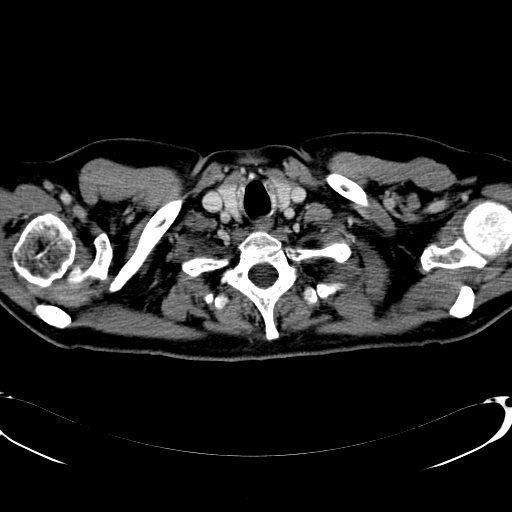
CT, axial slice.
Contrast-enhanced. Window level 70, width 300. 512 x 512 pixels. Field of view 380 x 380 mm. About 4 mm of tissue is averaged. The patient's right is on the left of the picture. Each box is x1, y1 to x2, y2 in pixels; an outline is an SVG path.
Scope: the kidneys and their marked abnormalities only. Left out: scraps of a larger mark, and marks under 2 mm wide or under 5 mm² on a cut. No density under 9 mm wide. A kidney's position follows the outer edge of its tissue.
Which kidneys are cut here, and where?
This slice is about 25 cm above the level of the kidneys and shows no kidney.
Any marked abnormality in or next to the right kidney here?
No.
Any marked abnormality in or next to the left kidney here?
No.